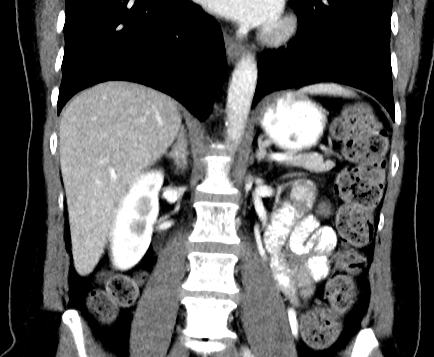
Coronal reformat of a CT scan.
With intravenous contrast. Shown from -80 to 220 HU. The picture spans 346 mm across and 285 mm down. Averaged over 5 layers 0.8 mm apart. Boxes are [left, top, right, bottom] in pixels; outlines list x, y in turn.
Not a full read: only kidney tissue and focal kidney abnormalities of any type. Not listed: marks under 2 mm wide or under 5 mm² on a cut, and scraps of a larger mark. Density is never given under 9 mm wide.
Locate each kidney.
Right kidney tissue: outline [153, 171, 159, 171, 162, 174, 163, 184, 157, 194, 159, 198, 159, 214, 152, 227, 150, 245, 142, 259, 135, 266, 127, 270, 118, 270, 113, 265, 112, 247, 115, 222, 117, 219, 117, 214, 122, 206, 122, 199, 133, 183, 137, 181, 142, 175, 147, 172]. The left renal parenchyma is at [291, 185, 308, 203].
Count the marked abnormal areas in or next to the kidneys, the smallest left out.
None.
No focal abnormality is marked in either kidney on this image.